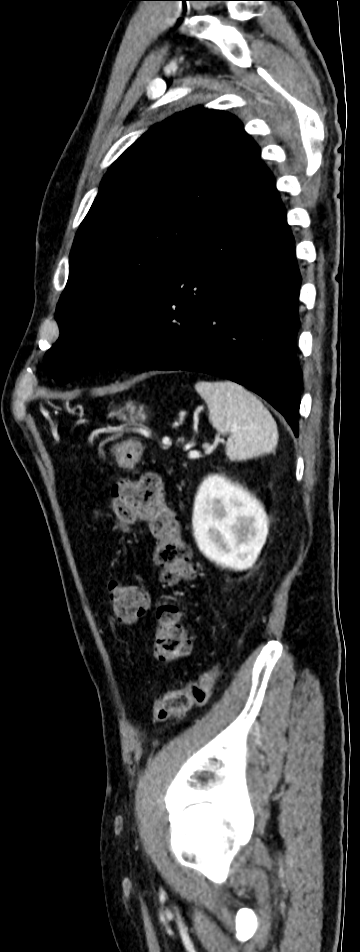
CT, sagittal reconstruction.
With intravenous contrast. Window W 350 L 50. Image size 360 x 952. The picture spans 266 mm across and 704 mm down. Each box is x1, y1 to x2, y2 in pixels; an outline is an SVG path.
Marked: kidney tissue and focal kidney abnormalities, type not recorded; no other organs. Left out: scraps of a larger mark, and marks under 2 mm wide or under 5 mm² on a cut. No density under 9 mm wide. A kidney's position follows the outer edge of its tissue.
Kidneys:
The left renal parenchyma is at x1=190 y1=472 x2=271 y2=572.
No focal lesion is recorded in the left kidney on this cut.